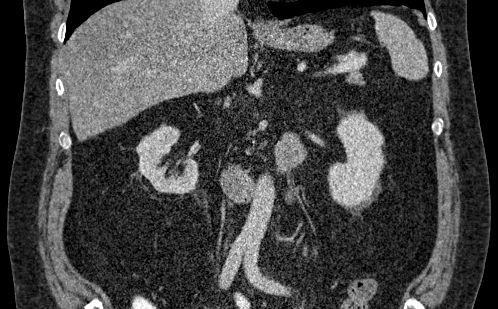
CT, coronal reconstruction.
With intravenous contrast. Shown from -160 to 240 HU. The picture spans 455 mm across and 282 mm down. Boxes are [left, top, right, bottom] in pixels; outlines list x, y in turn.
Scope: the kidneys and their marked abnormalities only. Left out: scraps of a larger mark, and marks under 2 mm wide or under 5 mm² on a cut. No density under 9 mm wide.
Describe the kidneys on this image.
The right renal parenchyma is at [136, 125, 200, 196]. The left renal parenchyma is at [326, 110, 386, 209].
No focal abnormality is recorded in either kidney on this cut.